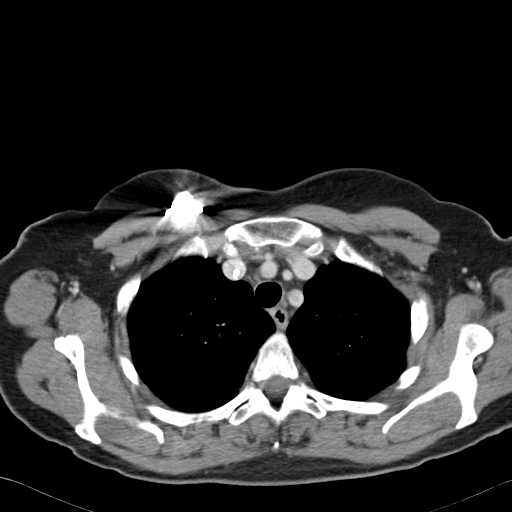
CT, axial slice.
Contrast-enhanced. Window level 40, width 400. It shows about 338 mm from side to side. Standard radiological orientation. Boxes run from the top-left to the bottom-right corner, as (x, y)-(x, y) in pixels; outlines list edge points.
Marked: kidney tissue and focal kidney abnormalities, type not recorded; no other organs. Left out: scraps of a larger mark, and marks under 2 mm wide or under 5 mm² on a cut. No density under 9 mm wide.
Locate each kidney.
The slice lies above the level of the kidneys, by roughly 19 cm; no kidney tissue is cut.
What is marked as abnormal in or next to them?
None.